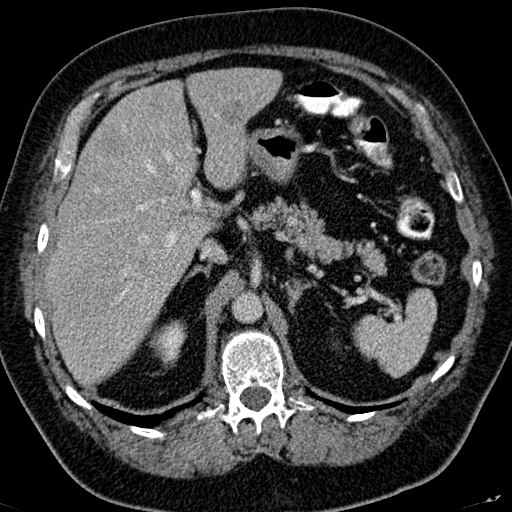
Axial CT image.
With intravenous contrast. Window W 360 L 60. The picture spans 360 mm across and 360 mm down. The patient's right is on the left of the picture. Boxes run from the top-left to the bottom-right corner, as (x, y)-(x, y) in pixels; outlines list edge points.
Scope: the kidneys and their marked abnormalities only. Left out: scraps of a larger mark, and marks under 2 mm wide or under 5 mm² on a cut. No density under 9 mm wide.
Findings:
Right kidney tissue: outline (175, 321) (182, 324) (183, 330) (185, 331) (185, 340) (183, 341) (181, 348) (179, 349) (178, 357) (174, 361) (170, 361) (169, 363) (165, 363) (162, 360) (162, 358) (158, 354) (156, 354) (155, 348) (151, 346) (151, 341) (154, 339) (154, 336) (158, 331) (163, 329) (165, 326) (168, 326) (171, 323) (174, 323), at the level of its upper pole. This cut lies at the very end of the left kidney.
The right kidney shows no marked abnormality here.